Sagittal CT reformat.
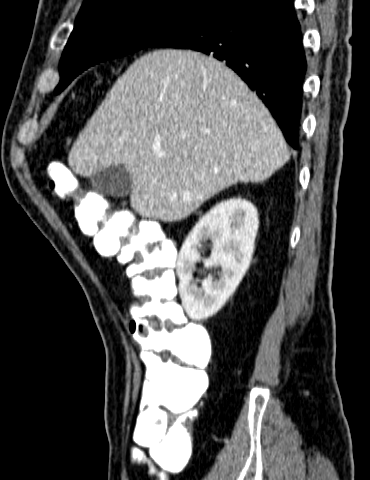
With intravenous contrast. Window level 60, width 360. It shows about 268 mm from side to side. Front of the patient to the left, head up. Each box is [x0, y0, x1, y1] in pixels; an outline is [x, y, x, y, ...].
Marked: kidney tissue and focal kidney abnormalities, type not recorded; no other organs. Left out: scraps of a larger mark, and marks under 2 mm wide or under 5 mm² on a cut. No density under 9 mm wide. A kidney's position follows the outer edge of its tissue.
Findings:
Right kidney tissue: [174, 197, 259, 321].
The right kidney shows no marked focal abnormality here.